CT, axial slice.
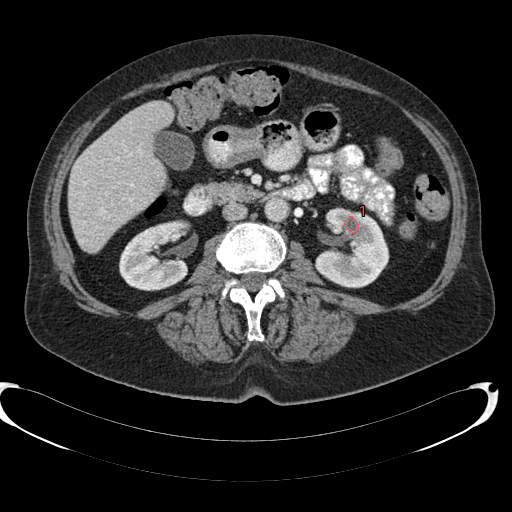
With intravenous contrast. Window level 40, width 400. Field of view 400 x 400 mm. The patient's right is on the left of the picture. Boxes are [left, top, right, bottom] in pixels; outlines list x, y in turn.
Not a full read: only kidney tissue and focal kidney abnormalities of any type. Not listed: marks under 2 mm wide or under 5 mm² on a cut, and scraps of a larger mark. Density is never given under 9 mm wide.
The right renal parenchyma is at [117, 219, 193, 293], cut through its mid portion. The left renal parenchyma is at [314, 206, 391, 290]; the slice crosses its mid portion.
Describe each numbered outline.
1. 10 mm abnormality of the left kidney, anterior part.